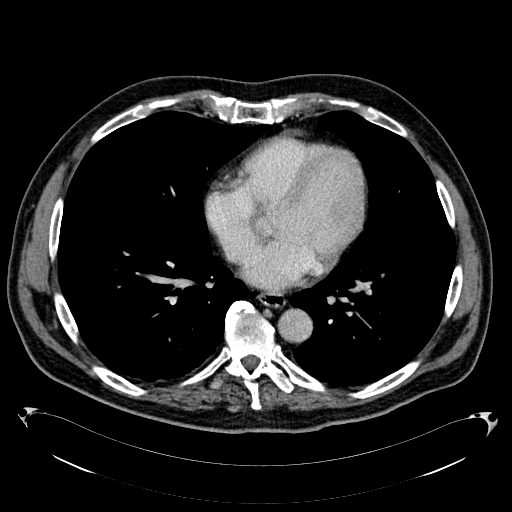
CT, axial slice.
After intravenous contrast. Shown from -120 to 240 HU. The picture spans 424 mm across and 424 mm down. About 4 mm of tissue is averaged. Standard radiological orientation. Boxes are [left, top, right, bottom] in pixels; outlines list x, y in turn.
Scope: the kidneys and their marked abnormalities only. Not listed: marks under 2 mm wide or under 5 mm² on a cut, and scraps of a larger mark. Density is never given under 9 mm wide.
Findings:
No kidney is on this slice, which lies roughly 10 cm above the level of the kidney.